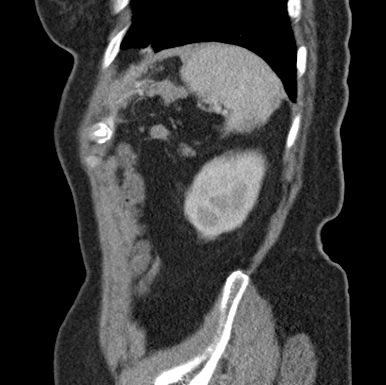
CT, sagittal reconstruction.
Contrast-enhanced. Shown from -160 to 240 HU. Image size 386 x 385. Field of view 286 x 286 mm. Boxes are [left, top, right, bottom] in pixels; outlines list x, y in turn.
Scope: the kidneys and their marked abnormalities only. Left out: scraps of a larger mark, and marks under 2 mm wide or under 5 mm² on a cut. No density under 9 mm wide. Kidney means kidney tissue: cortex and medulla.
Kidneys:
Left kidney tissue: [184, 150, 267, 240].
No focal abnormality is marked in the left kidney on this image.